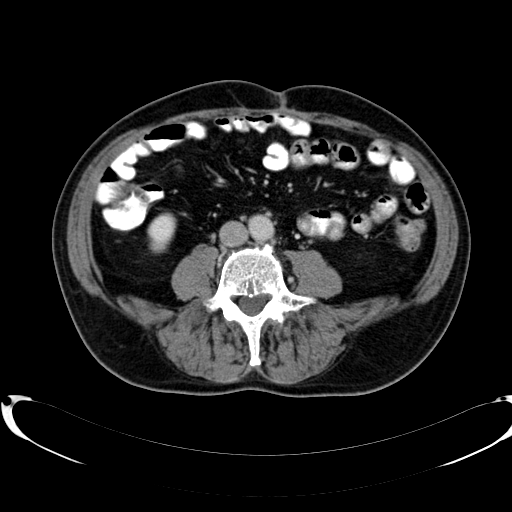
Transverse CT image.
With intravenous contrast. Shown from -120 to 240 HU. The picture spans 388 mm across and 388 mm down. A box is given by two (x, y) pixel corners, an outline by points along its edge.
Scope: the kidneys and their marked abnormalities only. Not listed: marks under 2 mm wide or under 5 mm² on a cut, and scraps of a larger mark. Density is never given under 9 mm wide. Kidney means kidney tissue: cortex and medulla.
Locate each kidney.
Right kidney tissue: (146, 210)-(179, 255); the slice crosses its lower third. This cut lies at the very end of the left kidney.
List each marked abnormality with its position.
None to list on this cut.